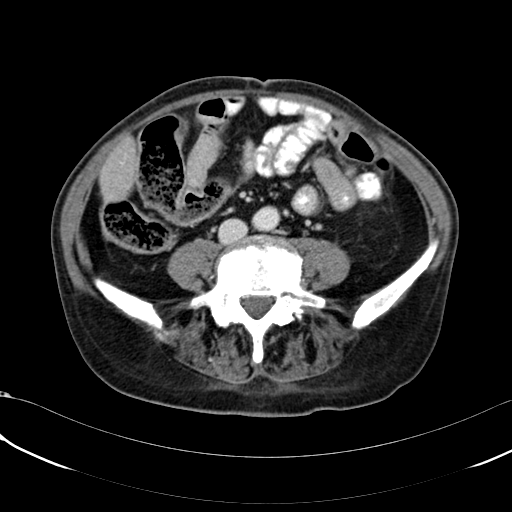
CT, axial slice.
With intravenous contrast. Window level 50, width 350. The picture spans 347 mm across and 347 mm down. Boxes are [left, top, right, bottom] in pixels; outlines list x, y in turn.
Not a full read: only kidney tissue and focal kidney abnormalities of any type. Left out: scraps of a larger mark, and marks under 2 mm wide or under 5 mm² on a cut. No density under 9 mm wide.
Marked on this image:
No kidney is on this slice, which lies less than 3 cm below the level of the kidneys.